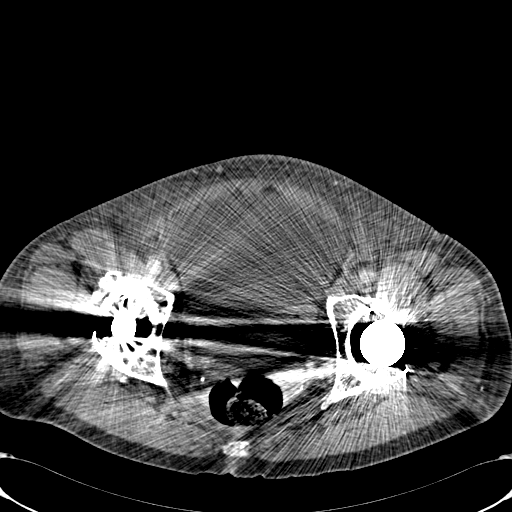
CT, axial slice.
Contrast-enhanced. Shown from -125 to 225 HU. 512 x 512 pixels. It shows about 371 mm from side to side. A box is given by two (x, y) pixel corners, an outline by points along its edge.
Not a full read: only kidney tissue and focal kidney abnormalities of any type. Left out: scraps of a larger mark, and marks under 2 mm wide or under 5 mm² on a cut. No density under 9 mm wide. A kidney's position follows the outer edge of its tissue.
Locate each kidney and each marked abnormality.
No kidney is on this slice, which lies roughly 14 cm below the level of the kidneys.